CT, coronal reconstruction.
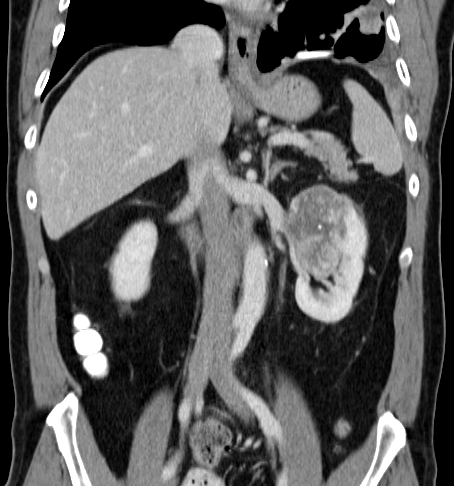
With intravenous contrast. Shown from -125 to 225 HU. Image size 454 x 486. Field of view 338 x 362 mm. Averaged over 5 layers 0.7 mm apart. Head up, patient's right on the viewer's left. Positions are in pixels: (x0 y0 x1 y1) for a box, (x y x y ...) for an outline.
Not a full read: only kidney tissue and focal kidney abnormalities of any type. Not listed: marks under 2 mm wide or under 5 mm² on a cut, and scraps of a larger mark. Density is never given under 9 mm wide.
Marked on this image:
Right kidney tissue: outline (138 222 152 222 155 224 157 232 156 244 154 248 154 255 151 266 148 270 147 289 140 298 131 302 126 302 121 300 114 292 111 266 116 251 124 236 131 227). Left kidney tissue: outline (354 217 359 218 368 234 366 242 367 249 364 259 362 276 357 292 352 300 352 306 346 316 338 323 322 323 309 316 299 306 296 300 295 290 298 276 292 265 293 261 290 252 292 251 295 255 298 264 308 274 314 293 319 293 321 280 326 280 326 284 322 289 324 292 327 292 333 282 333 275 336 273 336 267 343 256 343 253 338 248 338 245 346 241 346 224 350 223 351 223 348 220).
69 x 55 mm lesion of the left kidney, medial part, outline (324 183 331 186 337 192 341 194 346 194 353 200 354 202 351 211 354 216 357 216 352 218 349 221 351 223 346 225 346 242 338 246 338 247 343 252 343 257 336 268 336 274 332 274 329 276 313 276 307 274 298 265 295 256 289 248 288 242 280 230 282 228 282 219 287 214 291 199 300 192 315 185); attenuation near 70 HU, hypodense to the adjacent parenchyma (140 HU).
No lesion is recorded in the right kidney on this cut.